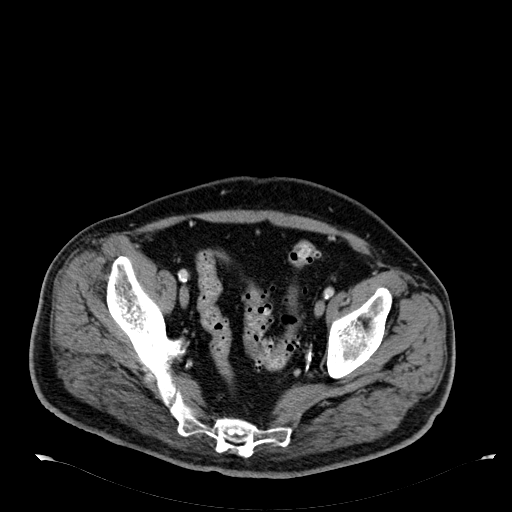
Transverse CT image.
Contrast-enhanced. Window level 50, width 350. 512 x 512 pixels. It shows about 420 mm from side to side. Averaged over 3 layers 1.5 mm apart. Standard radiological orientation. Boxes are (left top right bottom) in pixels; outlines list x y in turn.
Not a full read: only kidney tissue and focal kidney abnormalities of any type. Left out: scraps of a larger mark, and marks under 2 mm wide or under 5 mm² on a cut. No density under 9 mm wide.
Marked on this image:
The slice lies below the level of the kidneys, by roughly 14 cm; no kidney tissue is cut.